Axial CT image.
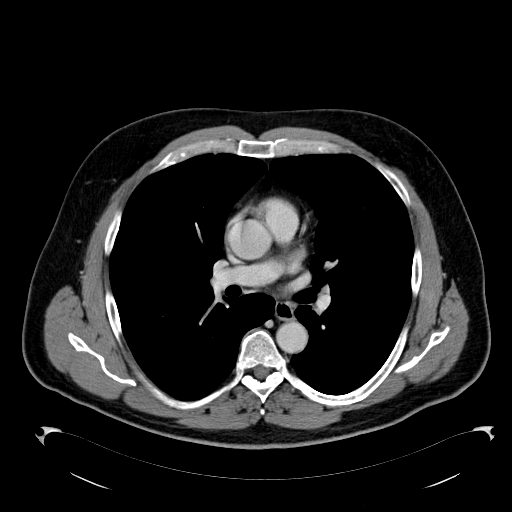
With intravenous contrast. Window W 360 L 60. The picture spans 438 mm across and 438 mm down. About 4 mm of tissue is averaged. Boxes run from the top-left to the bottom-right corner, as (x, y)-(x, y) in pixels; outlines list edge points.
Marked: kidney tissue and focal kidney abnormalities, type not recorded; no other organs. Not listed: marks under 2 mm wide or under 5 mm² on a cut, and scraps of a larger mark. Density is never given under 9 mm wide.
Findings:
The slice lies above the level of the kidneys, by about 15 cm; no kidney tissue is cut.